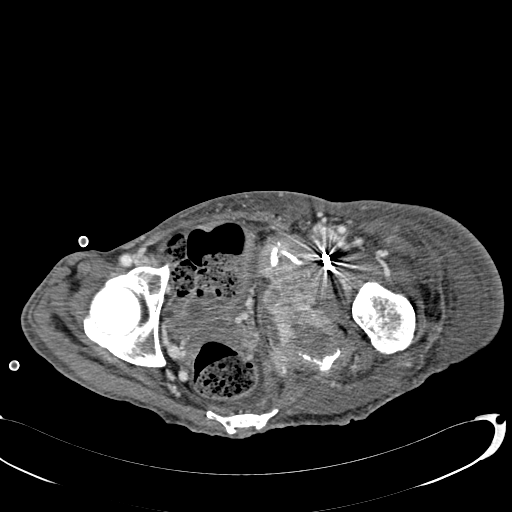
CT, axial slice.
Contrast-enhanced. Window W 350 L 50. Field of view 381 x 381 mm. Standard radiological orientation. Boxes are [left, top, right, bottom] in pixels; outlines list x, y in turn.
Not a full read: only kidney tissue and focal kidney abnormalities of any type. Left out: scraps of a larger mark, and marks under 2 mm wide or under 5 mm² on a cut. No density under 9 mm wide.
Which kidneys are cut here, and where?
No kidney is on this slice, which lies roughly 12 cm below the level of the kidney.
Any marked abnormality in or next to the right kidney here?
No.
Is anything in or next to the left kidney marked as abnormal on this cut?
No.